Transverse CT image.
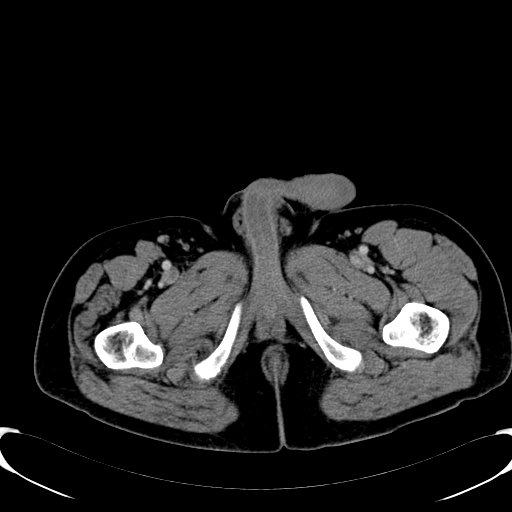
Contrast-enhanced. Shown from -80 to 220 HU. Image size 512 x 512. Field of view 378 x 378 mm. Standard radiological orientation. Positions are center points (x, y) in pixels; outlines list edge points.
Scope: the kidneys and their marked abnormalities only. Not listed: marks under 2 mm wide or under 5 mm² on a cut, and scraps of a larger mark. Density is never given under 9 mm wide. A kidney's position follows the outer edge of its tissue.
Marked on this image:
The slice lies below the level of the kidney, by about 21 cm; no kidney tissue is cut.